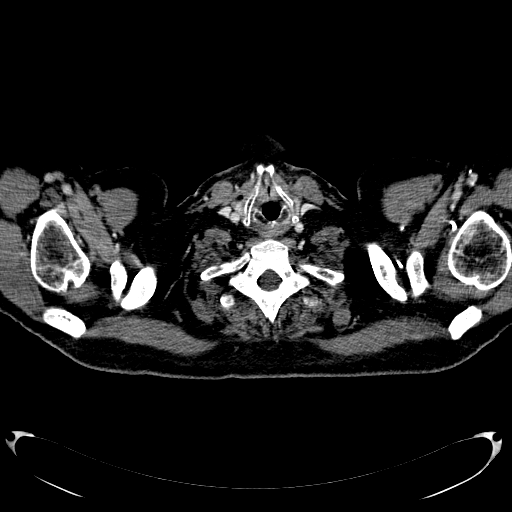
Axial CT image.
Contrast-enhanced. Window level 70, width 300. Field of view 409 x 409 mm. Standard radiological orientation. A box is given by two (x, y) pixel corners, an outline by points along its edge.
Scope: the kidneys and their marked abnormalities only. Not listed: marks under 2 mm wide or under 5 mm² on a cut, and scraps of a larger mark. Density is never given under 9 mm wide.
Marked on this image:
No kidney is on this slice, which lies roughly 26 cm above the level of the kidneys.